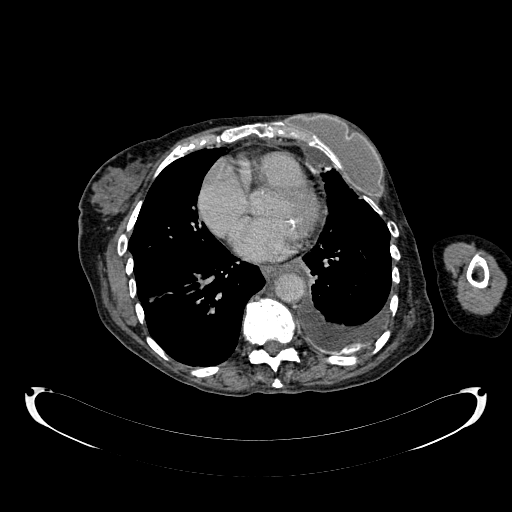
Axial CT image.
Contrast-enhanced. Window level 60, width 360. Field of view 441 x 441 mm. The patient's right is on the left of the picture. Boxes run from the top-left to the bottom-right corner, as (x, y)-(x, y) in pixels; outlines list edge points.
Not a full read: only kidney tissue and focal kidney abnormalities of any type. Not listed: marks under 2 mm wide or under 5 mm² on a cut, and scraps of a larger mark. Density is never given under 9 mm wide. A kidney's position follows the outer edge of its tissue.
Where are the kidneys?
No kidney is on this slice, which lies roughly 6 cm above the level of the kidneys.
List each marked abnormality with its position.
None.